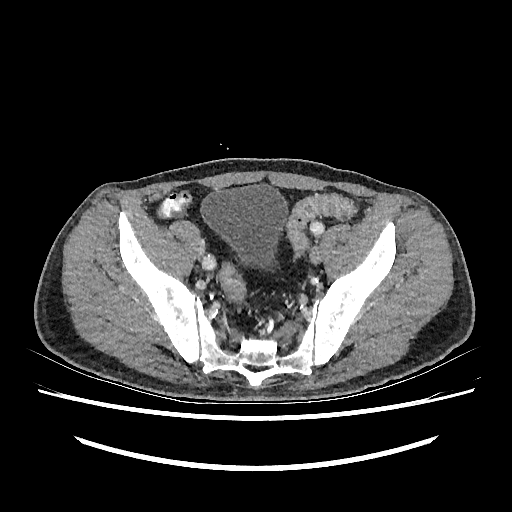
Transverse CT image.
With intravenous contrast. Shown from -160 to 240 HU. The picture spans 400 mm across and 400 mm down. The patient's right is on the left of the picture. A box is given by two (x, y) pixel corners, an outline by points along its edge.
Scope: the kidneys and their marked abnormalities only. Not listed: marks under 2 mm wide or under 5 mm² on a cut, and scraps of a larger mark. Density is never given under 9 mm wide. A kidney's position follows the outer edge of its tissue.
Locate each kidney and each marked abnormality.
The slice lies below the level of the kidneys, by roughly 11 cm; no kidney tissue is cut.